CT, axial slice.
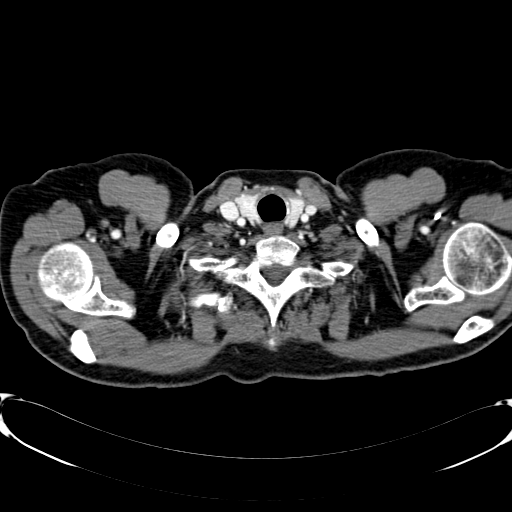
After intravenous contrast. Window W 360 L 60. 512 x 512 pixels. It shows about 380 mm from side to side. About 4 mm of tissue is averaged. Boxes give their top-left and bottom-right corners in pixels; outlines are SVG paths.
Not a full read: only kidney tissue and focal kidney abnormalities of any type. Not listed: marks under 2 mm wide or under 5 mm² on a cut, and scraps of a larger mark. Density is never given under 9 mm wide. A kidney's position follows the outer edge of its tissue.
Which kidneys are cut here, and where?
No kidney is on this slice, which lies roughly 31 cm above the level of the kidneys.
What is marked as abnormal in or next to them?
None.